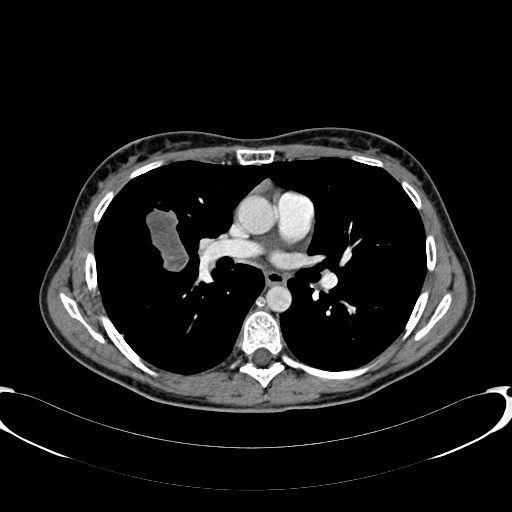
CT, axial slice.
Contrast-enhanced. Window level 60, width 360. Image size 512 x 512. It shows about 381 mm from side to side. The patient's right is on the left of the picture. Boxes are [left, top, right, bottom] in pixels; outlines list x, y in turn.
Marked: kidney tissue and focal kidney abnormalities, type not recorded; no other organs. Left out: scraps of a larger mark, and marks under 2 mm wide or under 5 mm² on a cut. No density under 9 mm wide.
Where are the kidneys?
This slice is roughly 13 cm above the level of the kidneys and shows no kidney.
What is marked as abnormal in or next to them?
None.